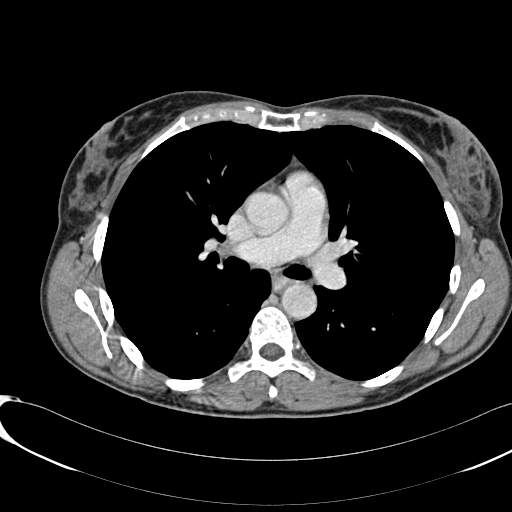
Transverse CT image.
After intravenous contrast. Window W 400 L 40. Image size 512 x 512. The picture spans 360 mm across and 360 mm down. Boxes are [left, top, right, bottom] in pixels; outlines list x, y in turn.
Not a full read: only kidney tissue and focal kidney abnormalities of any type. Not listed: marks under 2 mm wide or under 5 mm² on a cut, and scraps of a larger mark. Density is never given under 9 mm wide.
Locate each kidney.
No kidney is on this slice, which lies about 12 cm above the level of the kidneys.
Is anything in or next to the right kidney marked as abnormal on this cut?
No.
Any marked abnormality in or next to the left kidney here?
No.